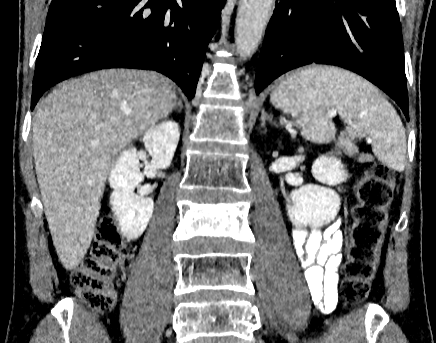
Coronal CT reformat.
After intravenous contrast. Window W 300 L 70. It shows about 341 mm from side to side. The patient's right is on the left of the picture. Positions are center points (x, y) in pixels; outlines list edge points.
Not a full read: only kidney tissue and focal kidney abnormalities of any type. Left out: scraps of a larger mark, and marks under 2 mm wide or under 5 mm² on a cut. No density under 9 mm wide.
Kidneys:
Right kidney tissue: in two parts, outline (126, 152) (135, 152) (141, 170) (141, 175) (144, 180) (135, 189) (135, 193) (141, 197) (151, 198) (153, 200) (151, 215) (145, 229) (140, 236) (133, 238) (126, 235) (123, 232) (119, 220) (113, 214) (112, 206) (112, 192) (115, 190) (111, 187) (111, 177) (113, 175) (113, 170) (115, 169) (115, 166) and outline (169, 121) (172, 121) (180, 130) (180, 138) (174, 150) (174, 154) (171, 157) (170, 163) (168, 165) (161, 165) (152, 160) (152, 156) (143, 137) (153, 128) (158, 125) (165, 124). Left kidney tissue: in two parts, outline (304, 185) (322, 186) (325, 189) (332, 189) (340, 194) (341, 206) (338, 209) (334, 219) (329, 223) (315, 226) (312, 224) (297, 224) (291, 219) (290, 202) (293, 200) (293, 191) and outline (322, 156) (328, 156) (332, 160) (336, 160) (341, 163) (346, 172) (345, 182) (322, 183) (315, 179) (315, 176) (312, 172) (312, 166) (313, 165) (314, 166) (320, 157).
No focal abnormality is marked in either kidney on this image.